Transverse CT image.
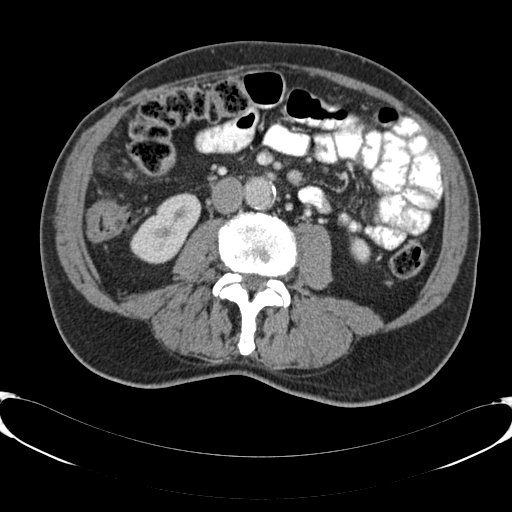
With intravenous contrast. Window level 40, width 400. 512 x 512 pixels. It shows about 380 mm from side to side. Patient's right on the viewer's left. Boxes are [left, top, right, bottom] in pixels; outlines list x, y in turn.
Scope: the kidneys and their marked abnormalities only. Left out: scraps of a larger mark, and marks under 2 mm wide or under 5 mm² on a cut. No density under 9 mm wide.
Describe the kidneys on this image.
Right kidney tissue: outline [178, 194, 194, 194, 198, 198, 201, 204, 201, 214, 199, 215, 199, 219, 187, 235, 181, 248, 174, 257, 164, 263, 148, 263, 140, 257, 138, 257, 132, 250, 133, 234, 145, 222, 147, 218, 152, 216, 157, 211, 160, 205]; the slice crosses its lower third. Left kidney tissue: outline [354, 239, 363, 240, 367, 244, 371, 254, 369, 261, 362, 263, 358, 260, 356, 257, 356, 254, 352, 248, 352, 243], at the level of its lower third.
No lesion is recorded in either kidney on this cut.